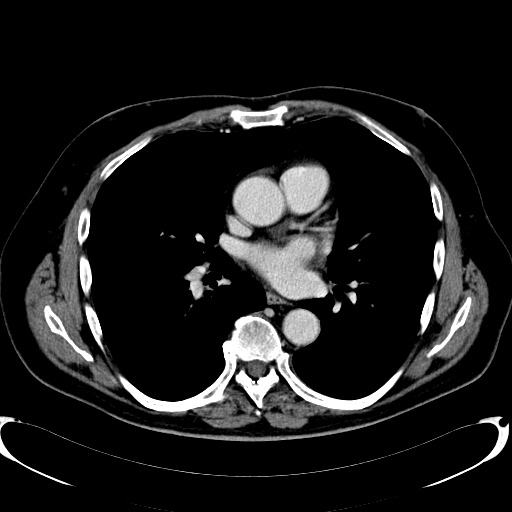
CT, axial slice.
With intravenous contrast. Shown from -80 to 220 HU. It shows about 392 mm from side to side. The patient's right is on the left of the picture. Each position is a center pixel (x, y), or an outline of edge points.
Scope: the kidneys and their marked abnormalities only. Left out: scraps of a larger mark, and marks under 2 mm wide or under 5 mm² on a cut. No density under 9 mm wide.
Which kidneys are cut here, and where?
This slice is roughly 13 cm above the level of the kidneys and shows no kidney.
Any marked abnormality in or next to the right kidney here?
No.
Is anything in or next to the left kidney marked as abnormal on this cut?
No.